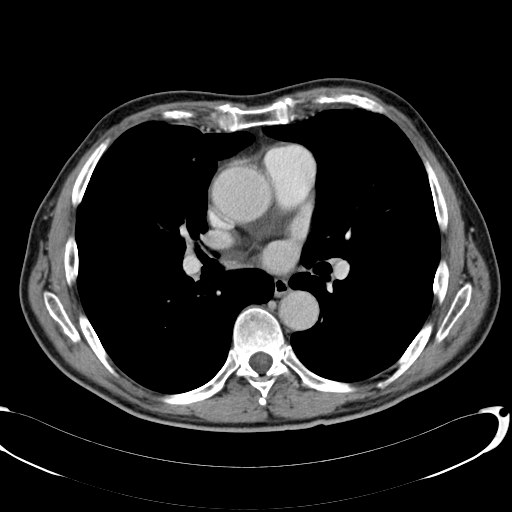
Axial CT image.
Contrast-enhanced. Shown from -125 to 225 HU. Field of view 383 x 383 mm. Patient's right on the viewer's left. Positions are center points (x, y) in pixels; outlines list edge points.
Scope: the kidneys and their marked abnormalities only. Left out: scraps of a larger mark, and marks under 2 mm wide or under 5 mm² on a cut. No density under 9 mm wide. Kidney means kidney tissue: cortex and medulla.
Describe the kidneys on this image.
The slice lies above the level of the kidneys, by roughly 15 cm; no kidney tissue is cut.